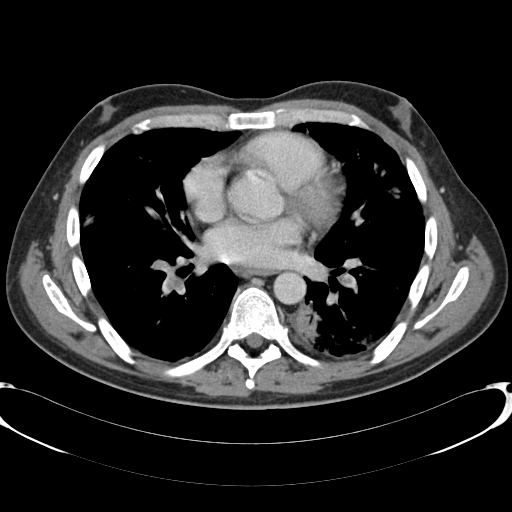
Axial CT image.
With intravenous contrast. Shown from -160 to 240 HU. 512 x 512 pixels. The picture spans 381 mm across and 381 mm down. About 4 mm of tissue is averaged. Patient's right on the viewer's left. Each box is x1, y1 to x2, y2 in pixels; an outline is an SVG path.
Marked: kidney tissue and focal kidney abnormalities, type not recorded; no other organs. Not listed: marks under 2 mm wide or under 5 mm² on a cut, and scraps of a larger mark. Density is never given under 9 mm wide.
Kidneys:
This slice is about 11 cm above the level of the kidneys and shows no kidney.